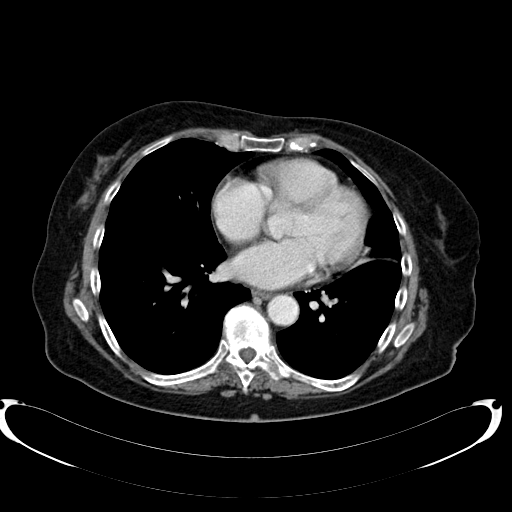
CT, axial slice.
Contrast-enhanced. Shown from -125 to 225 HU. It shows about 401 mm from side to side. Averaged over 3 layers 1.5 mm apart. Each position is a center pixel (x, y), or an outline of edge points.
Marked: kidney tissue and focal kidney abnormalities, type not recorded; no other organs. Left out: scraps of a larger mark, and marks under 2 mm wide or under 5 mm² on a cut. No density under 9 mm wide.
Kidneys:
No kidney is on this slice, which lies about 9 cm above the level of the kidneys.